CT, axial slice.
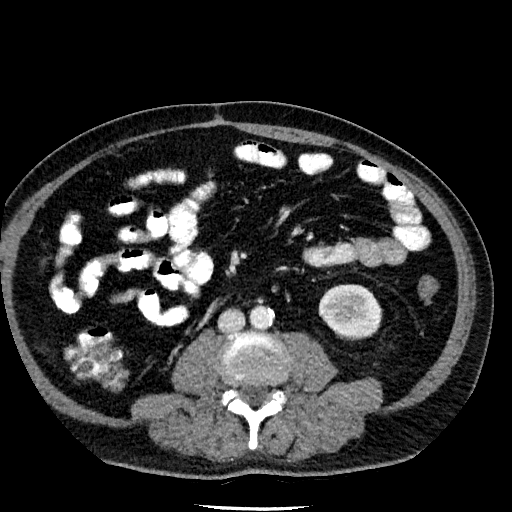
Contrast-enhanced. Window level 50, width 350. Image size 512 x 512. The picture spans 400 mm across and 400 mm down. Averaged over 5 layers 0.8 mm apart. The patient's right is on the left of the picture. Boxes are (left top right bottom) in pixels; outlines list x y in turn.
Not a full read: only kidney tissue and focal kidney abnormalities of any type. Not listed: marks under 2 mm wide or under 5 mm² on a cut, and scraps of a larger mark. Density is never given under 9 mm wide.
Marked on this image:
The right kidney is not seen on this cut. The left renal parenchyma is at (318 282 384 339), cut through its lower third.
No focal abnormality is marked in the left kidney on this image.